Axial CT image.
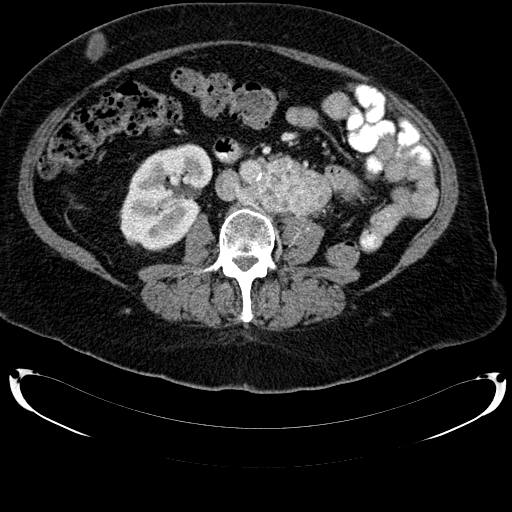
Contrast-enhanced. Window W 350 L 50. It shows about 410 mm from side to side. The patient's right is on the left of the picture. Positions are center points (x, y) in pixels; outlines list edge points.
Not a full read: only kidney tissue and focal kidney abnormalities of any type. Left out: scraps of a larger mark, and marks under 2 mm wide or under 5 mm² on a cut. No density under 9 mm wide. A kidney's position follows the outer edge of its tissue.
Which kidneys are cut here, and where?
Right kidney tissue: outline (182, 146) (199, 146) (197, 148) (207, 154) (208, 159) (210, 161) (210, 177) (208, 182) (201, 185) (195, 185) (191, 182) (190, 177) (188, 175) (173, 175) (171, 177) (171, 183) (170, 180) (168, 178) (164, 182) (166, 185) (166, 190) (168, 192) (168, 200) (169, 200) (169, 187) (171, 201) (173, 203) (177, 203) (182, 199) (193, 202) (199, 207) (199, 213) (192, 224) (184, 233) (169, 245) (164, 247) (150, 247) (131, 242) (125, 236) (122, 214) (124, 205) (126, 203) (126, 197) (127, 200) (128, 200) (131, 181) (134, 173) (136, 177) (137, 172) (138, 173) (142, 169) (142, 165) (143, 167) (145, 163) (149, 160) (149, 157) (152, 159) (155, 157) (151, 155) (158, 155) (170, 152) (165, 150) (176, 151). There is no left kidney.
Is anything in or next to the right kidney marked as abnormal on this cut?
No. The right kidney shows no marked abnormality here.
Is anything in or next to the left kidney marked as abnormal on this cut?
No.